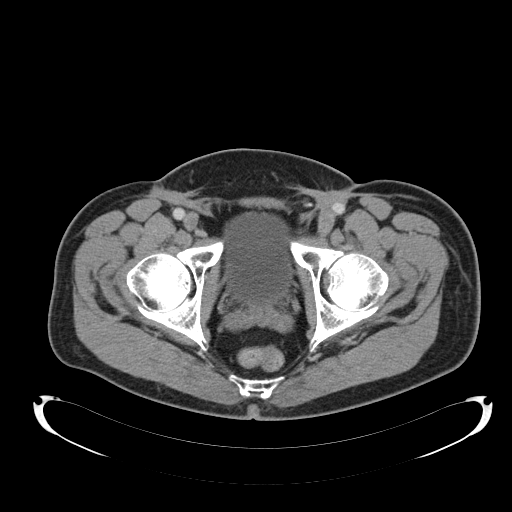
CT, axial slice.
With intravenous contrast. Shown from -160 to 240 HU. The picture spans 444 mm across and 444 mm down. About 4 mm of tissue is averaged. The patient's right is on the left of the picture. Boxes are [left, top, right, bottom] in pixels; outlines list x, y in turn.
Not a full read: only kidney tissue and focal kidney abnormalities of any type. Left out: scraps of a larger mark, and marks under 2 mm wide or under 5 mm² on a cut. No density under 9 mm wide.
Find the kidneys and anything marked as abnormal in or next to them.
The slice lies below the level of the kidneys, by about 17 cm; no kidney tissue is cut.